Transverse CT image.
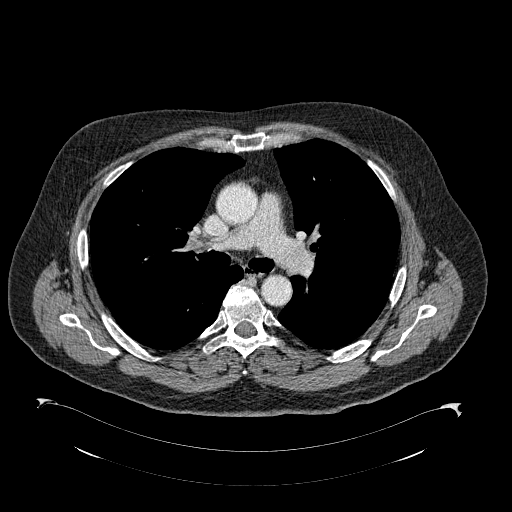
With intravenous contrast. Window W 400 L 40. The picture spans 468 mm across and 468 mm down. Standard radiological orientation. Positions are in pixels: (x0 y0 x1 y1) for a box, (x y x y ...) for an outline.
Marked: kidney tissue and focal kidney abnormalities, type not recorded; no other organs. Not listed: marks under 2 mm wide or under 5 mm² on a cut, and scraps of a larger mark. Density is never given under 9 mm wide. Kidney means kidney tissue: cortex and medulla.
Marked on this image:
No kidney is on this slice, which lies roughly 15 cm above the level of the kidneys.